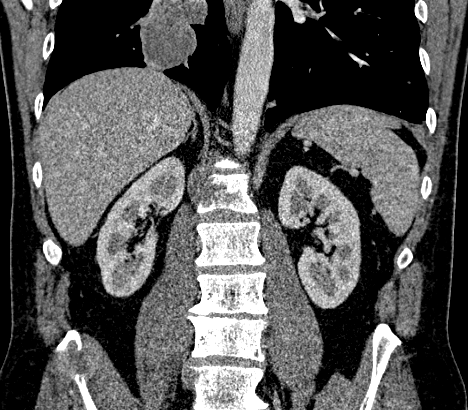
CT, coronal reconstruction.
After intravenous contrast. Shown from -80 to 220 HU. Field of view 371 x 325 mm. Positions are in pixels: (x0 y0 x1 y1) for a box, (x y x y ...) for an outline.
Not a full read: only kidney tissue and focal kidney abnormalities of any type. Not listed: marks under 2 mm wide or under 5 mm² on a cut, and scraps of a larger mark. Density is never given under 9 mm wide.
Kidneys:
Right kidney tissue: outline (169 158 175 158 180 161 185 169 185 188 182 199 177 207 171 212 166 213 164 212 165 210 163 208 159 207 154 202 148 209 148 217 138 217 136 219 134 228 130 236 130 240 124 248 125 250 131 255 128 261 132 262 138 258 136 256 132 256 132 252 143 242 145 239 144 237 147 234 156 235 156 238 153 240 156 244 154 253 155 260 152 270 141 288 137 292 128 297 117 297 106 289 101 279 100 268 96 262 96 244 102 229 102 225 110 210 128 188 158 164). Left kidney tissue: outline (294 166 300 166 314 171 326 178 332 184 340 189 353 204 358 215 358 220 361 224 361 259 359 280 344 302 336 308 319 307 311 300 300 281 297 264 303 249 306 247 310 247 327 257 327 262 329 264 332 261 335 246 329 242 329 231 326 228 327 225 325 223 317 221 317 217 322 213 318 210 317 210 314 213 307 214 300 220 301 222 305 224 299 229 291 229 285 227 278 215 278 201 282 186 287 172).
No focal abnormality is marked in either kidney on this image.